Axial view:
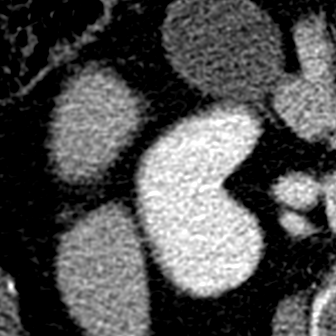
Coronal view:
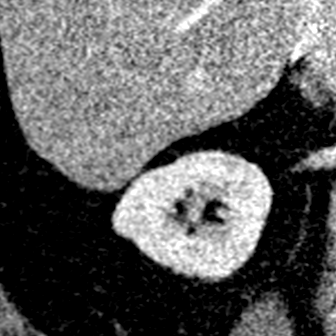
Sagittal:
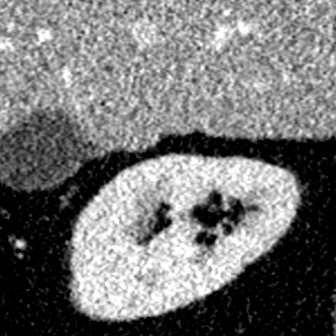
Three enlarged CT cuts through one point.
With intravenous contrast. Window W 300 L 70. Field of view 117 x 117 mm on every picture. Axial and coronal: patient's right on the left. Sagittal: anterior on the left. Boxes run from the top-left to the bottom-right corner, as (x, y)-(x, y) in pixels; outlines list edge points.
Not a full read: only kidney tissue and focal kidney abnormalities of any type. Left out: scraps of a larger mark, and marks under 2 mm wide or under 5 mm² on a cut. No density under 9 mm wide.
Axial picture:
Right kidney (137, 105)-(264, 297).
No focal abnormality is recorded in the right kidney on this cut.
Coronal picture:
The right renal parenchyma is at (114, 147)-(273, 280).
The right kidney shows no marked focal abnormality here.
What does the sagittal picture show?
Right kidney tissue: (69, 150)-(303, 321).
No focal abnormality is recorded in the right kidney on this cut.